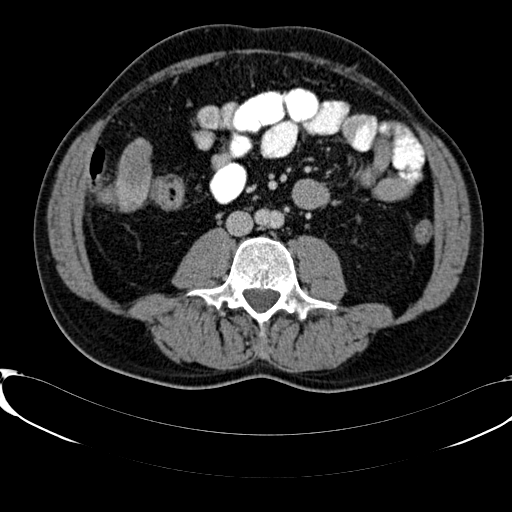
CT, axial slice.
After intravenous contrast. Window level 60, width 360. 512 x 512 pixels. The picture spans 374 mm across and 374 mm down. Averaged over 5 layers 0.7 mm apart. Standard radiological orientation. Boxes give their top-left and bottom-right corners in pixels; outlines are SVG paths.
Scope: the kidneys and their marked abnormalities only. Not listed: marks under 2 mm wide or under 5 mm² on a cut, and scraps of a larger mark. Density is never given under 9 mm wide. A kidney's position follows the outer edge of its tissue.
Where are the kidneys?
No kidney is on this slice, which lies less than 3 cm below the level of the kidneys.
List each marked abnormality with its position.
None.